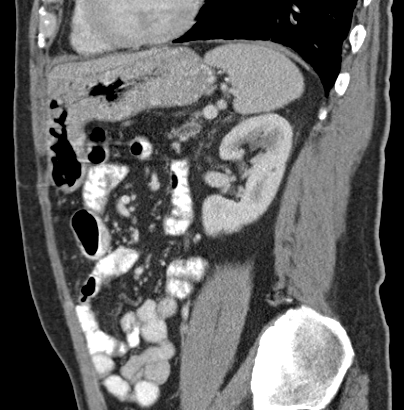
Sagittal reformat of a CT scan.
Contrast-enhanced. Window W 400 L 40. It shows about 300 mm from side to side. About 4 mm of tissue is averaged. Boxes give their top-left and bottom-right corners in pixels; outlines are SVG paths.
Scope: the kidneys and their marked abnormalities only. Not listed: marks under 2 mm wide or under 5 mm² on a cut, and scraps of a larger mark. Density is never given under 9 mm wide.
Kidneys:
Left kidney tissue: x1=199 y1=112 x2=295 y2=238.
The left kidney shows no marked lesion here.